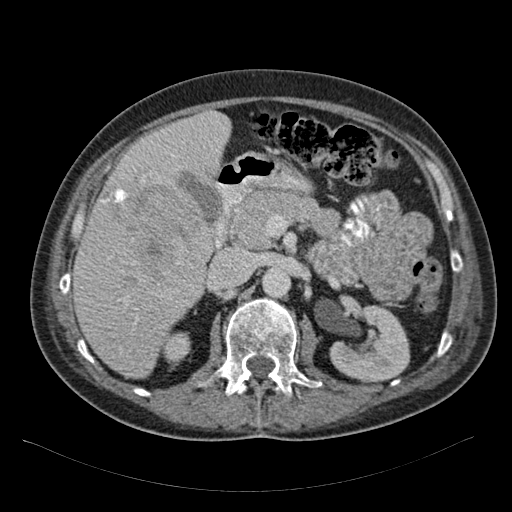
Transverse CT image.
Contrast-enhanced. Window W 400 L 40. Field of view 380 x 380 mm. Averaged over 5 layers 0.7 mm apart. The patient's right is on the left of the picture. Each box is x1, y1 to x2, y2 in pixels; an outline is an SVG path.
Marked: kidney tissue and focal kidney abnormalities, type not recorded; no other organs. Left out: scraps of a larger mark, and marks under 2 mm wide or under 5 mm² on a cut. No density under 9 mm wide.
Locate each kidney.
Right kidney tissue: x1=163 y1=333 x2=192 y2=367, cut through its upper pole. The left renal parenchyma is at x1=329 y1=304 x2=412 y2=384, cut through its interpolar region.
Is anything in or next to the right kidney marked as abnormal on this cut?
No. No abnormality is recorded in the right kidney on this cut.
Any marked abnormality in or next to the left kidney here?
No. No abnormality is recorded in the left kidney on this cut.